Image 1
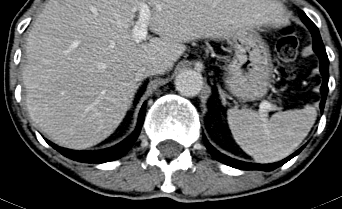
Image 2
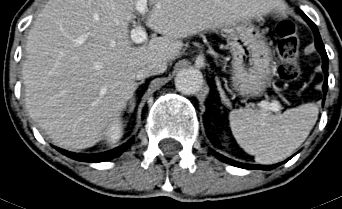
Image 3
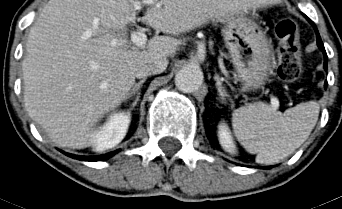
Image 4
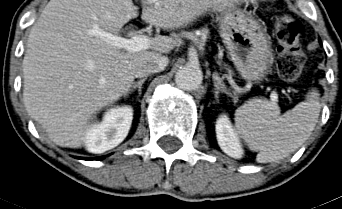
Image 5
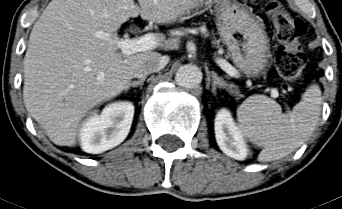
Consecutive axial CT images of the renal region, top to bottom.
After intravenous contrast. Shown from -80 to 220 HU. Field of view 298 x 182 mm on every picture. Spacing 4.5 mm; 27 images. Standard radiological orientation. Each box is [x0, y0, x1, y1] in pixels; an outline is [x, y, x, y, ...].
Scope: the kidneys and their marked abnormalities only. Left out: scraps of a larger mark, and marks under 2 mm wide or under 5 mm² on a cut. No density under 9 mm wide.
The right kidney comes into view on image 2. The left kidney comes into view on image 3. No focal lesion is marked on images 1 to 5.
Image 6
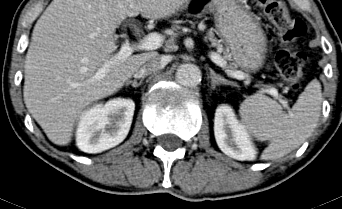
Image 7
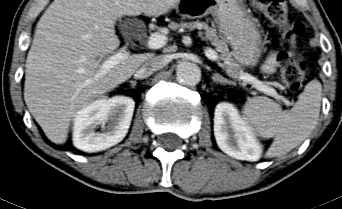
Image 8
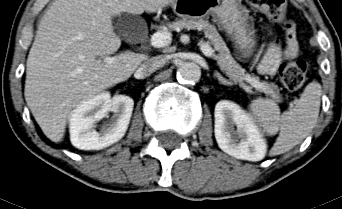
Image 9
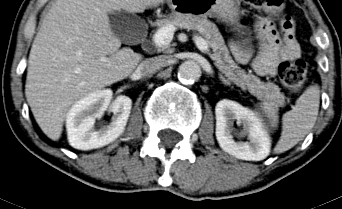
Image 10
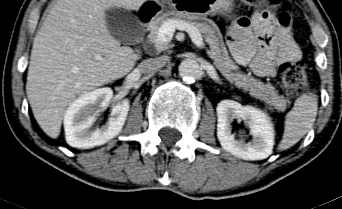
On image 9, right kidney [65, 87, 134, 152] and left kidney [214, 97, 273, 163]. Images 6 to 10: no focal lesion recorded.
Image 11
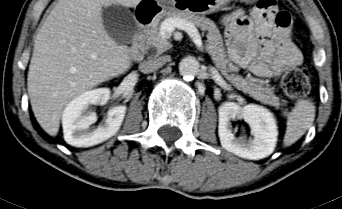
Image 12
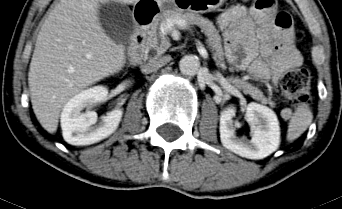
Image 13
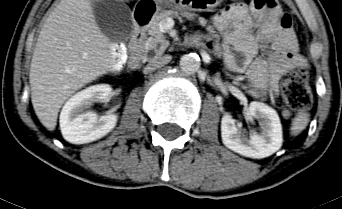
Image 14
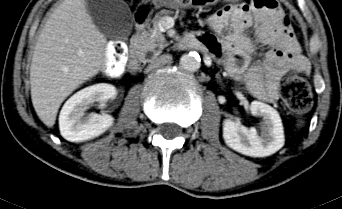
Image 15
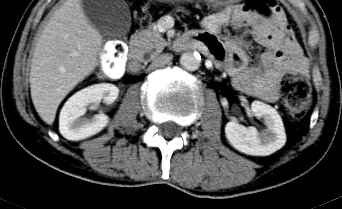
Image 14: right kidney [57, 81, 119, 144] and left kidney [221, 99, 287, 160]. Focal lesion of the right kidney, seen on image 12, [72, 132, 77, 137]; smaller than 5 mm in this plane.
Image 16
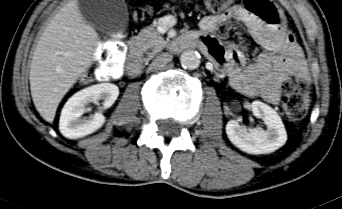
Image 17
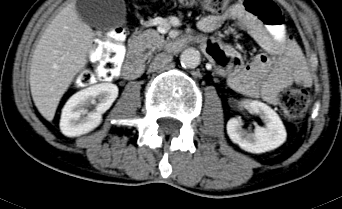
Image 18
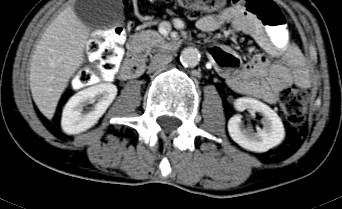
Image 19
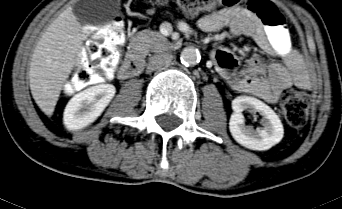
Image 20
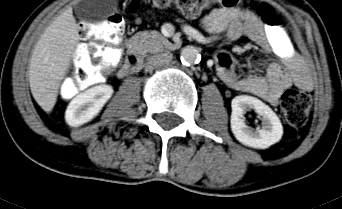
Image 20: right kidney [63, 83, 115, 129] and left kidney [229, 93, 285, 151]. No focal lesion is marked on images 16 to 20.
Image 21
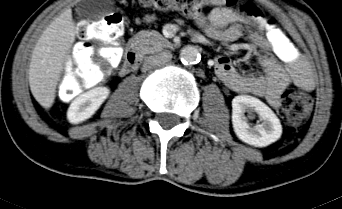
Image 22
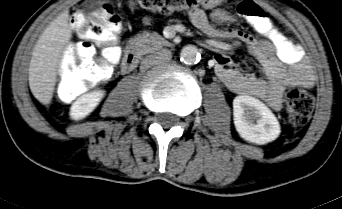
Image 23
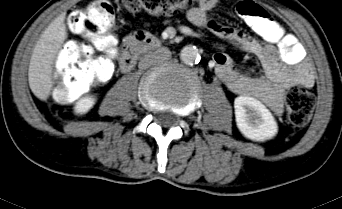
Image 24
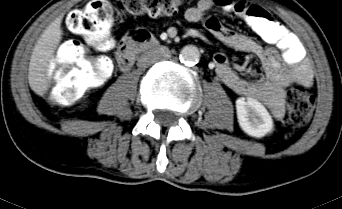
Image 22: right kidney [68, 87, 108, 122] and left kidney [231, 93, 282, 147]. Focal lesion of the left kidney, seen on image 24, [243, 97, 248, 103]; smaller than 5 mm in this plane. Right kidney: last seen on image 23.
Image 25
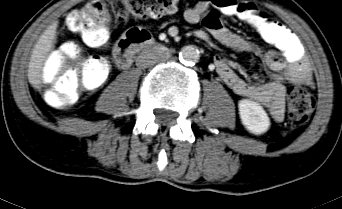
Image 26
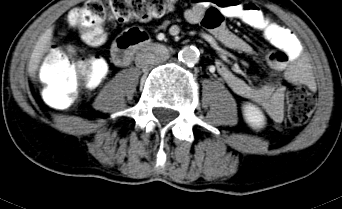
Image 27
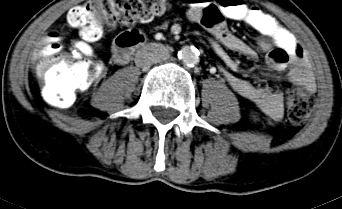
Image 26: left kidney [240, 100, 268, 132]. Left kidney: last seen on image 26.
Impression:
The right kidney measures about 11 cm from pole to pole (tissue volume about 140 mL), with one marked focal lesion.
The left kidney measures about 12 cm from pole to pole (tissue volume about 140 mL), with one marked focal lesion.